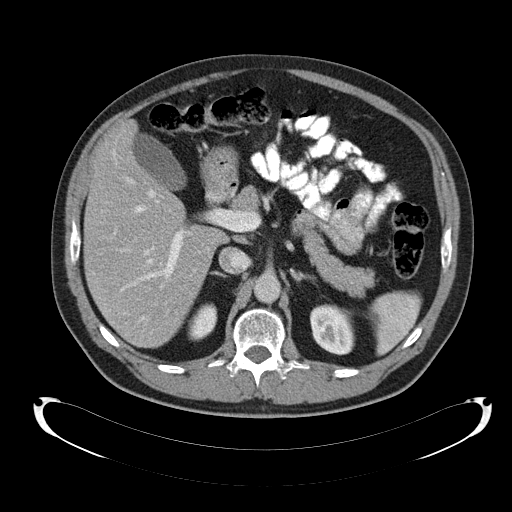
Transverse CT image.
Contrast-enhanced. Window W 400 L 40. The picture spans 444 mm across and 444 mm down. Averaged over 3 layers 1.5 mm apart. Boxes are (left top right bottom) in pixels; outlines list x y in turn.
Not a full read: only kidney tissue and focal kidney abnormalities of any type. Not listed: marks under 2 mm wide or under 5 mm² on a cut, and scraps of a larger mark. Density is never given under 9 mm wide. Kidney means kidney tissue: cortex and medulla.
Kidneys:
Right kidney tissue: (189 303 219 341), at the level of its upper third. The left renal parenchyma is at (308 304 356 357), at the level of its upper third.
No abnormality is recorded in either kidney on this cut.